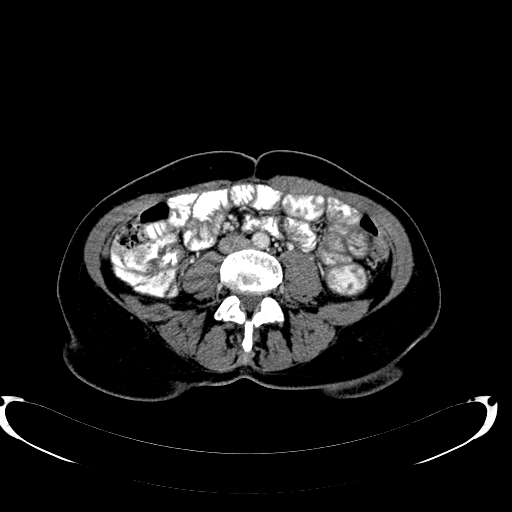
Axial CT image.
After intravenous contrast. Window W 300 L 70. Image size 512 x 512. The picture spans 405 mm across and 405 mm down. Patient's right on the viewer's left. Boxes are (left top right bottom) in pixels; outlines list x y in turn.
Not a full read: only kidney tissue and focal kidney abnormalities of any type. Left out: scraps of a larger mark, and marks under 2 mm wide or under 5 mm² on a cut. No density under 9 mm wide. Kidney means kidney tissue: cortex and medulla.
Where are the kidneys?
The slice lies below the level of the kidney, by less than 3 cm; no kidney tissue is cut.
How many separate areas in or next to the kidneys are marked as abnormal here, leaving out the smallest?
None.